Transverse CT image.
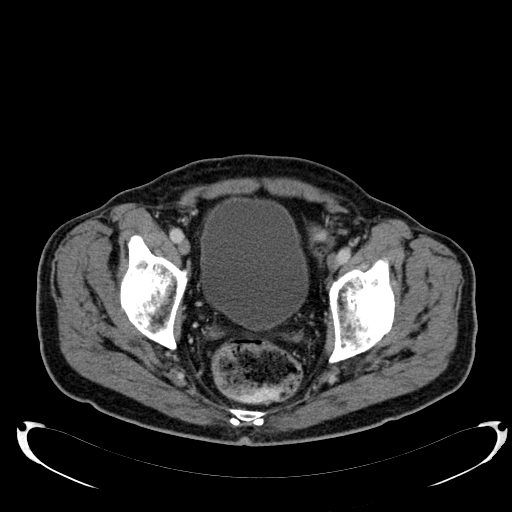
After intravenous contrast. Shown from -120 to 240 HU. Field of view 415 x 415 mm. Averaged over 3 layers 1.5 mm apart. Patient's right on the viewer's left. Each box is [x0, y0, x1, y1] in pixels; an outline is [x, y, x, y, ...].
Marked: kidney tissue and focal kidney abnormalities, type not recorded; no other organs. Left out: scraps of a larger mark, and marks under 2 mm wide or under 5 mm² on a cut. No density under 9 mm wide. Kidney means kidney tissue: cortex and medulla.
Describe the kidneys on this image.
This slice is roughly 14 cm below the level of the kidneys and shows no kidney.